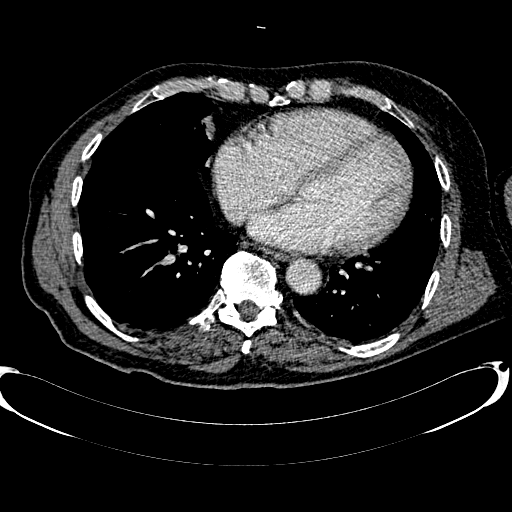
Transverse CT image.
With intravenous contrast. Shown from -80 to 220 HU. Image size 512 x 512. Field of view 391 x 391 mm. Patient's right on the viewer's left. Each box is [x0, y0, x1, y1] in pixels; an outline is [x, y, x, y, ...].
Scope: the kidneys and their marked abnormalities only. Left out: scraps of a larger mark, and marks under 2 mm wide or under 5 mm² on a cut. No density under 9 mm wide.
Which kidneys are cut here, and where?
The slice lies above the level of the kidneys, by about 9 cm; no kidney tissue is cut.
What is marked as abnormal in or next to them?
None.